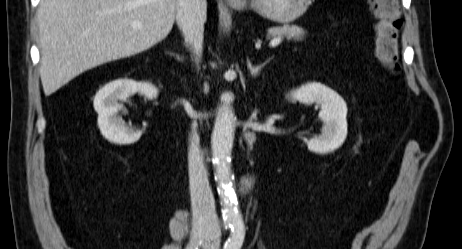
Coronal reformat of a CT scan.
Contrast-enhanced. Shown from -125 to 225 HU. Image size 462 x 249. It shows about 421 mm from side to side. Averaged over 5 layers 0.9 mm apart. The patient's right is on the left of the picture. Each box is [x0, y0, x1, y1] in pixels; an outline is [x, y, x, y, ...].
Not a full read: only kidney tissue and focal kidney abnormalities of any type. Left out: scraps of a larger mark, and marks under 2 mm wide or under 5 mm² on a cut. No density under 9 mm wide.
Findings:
Right kidney tissue: outline [116, 79, 134, 79, 136, 81, 148, 81, 158, 90, 158, 97, 155, 100, 147, 99, 142, 94, 137, 93, 128, 96, 120, 101, 119, 105, 123, 108, 122, 111, 125, 112, 122, 115, 122, 118, 124, 121, 133, 129, 141, 131, 141, 137, 139, 140, 131, 144, 117, 144, 109, 141, 102, 135, 98, 125, 98, 114, 94, 110, 93, 106, 93, 99, 95, 94, 108, 82, 114, 81]. Left kidney tissue: outline [316, 81, 326, 85, 338, 94, 340, 94, 347, 104, 347, 135, 343, 144, 337, 150, 330, 153, 311, 152, 309, 151, 307, 144, 313, 137, 321, 134, 323, 131, 325, 125, 319, 118, 319, 112, 322, 109, 321, 107, 316, 102, 299, 102, 297, 100, 291, 100, 288, 96, 292, 94, 302, 84].
No abnormality is recorded in either kidney on this cut.